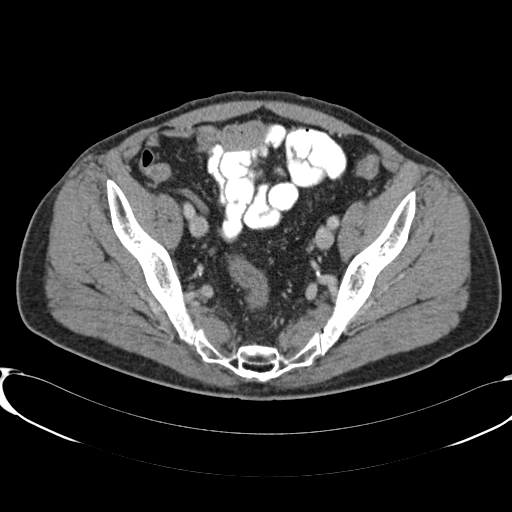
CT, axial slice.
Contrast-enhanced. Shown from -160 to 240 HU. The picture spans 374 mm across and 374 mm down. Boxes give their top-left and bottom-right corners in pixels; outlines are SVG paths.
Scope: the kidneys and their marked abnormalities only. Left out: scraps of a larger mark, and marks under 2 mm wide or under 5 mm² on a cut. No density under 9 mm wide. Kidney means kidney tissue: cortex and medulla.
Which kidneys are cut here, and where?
The slice lies below the level of the kidneys, by about 13 cm; no kidney tissue is cut.
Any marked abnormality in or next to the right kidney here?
No.
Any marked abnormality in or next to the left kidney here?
No.